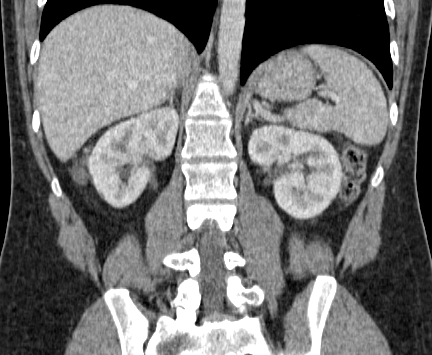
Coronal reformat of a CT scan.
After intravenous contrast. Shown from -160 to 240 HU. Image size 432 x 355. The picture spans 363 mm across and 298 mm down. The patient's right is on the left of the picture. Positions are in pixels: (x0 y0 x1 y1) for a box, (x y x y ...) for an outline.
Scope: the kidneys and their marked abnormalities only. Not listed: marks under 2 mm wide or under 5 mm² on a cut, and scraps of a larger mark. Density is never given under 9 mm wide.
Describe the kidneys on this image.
Right kidney (87 107 181 211). Left kidney tissue: (247 125 343 222).
No focal lesion is recorded in either kidney on this cut.